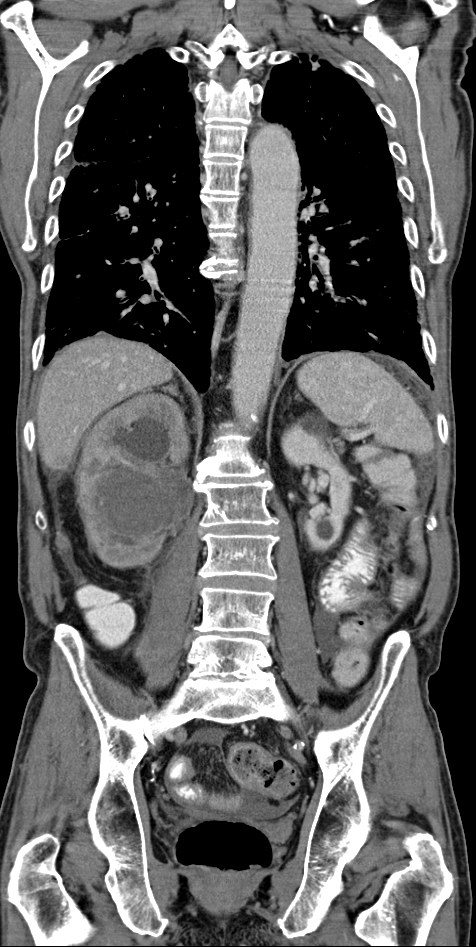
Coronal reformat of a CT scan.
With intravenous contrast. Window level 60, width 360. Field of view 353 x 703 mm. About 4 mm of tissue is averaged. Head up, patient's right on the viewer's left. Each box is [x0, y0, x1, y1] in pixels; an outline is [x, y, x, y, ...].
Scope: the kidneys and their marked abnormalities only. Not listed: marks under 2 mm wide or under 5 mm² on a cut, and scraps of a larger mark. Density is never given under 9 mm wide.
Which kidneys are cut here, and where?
Right kidney tissue: outline [145, 394, 161, 394, 174, 402, 185, 423, 190, 449, 185, 455, 185, 463, 164, 462, 163, 460, 170, 453, 171, 445, 168, 441, 169, 435, 154, 422, 150, 420, 140, 420, 131, 425, 116, 438, 116, 440, 131, 459, 131, 462, 105, 463, 92, 475, 91, 476, 93, 478, 84, 488, 84, 494, 91, 501, 96, 511, 98, 517, 98, 526, 102, 528, 115, 529, 125, 533, 127, 537, 123, 541, 126, 544, 131, 544, 134, 541, 135, 540, 131, 538, 132, 536, 150, 534, 155, 532, 159, 528, 167, 527, 164, 543, 160, 553, 151, 563, 131, 567, 115, 567, 105, 563, 102, 560, 97, 550, 91, 544, 90, 538, 87, 535, 86, 527, 82, 517, 83, 510, 78, 502, 77, 497, 77, 467, 79, 465, 79, 460, 82, 453, 82, 440, 95, 424, 102, 417, 122, 404, 134, 397]. Left kidney tissue: outline [297, 419, 300, 420, 300, 426, 308, 434, 315, 435, 326, 432, 333, 452, 337, 455, 341, 464, 352, 477, 349, 514, 345, 519, 343, 530, 337, 541, 326, 551, 323, 552, 315, 550, 311, 546, 304, 528, 306, 520, 311, 515, 327, 515, 330, 512, 330, 481, 326, 477, 324, 472, 313, 463, 292, 464, 289, 462, 286, 453, 283, 450, 285, 437, 284, 433, 290, 425].
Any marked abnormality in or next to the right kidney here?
Yes. The right kidney has a focal lesion of 81 x 57 mm, medial part, outline [167, 461, 183, 462, 187, 464, 188, 478, 193, 491, 193, 494, 186, 503, 187, 512, 180, 523, 161, 528, 152, 534, 137, 536, 128, 536, 114, 529, 100, 528, 97, 526, 96, 523, 98, 521, 98, 518, 96, 512, 91, 502, 84, 495, 84, 487, 93, 478, 91, 475, 101, 465, 104, 463]; average density 30 HU, hypodense to the adjacent parenchyma (60 HU).
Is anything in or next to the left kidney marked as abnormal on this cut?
Yes. Focal lesion of the left kidney, upper pole, 20 x 20 mm, at [299, 409, 327, 436]; mean about 5 HU, lower than the kidney tissue beside it (about 110 HU). The left kidney has a focal lesion of 15 x 13 mm, lower pole, at [316, 520, 334, 541]; mean about 5 HU, near water density.